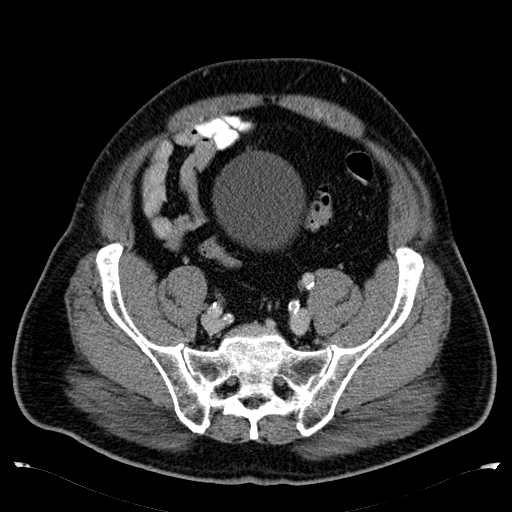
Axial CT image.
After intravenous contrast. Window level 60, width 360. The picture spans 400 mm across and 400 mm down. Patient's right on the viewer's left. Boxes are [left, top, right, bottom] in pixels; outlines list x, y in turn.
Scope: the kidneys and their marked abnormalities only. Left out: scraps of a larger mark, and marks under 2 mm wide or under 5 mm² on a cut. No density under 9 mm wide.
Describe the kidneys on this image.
The slice lies below the level of the kidneys, by roughly 9 cm; no kidney tissue is cut.